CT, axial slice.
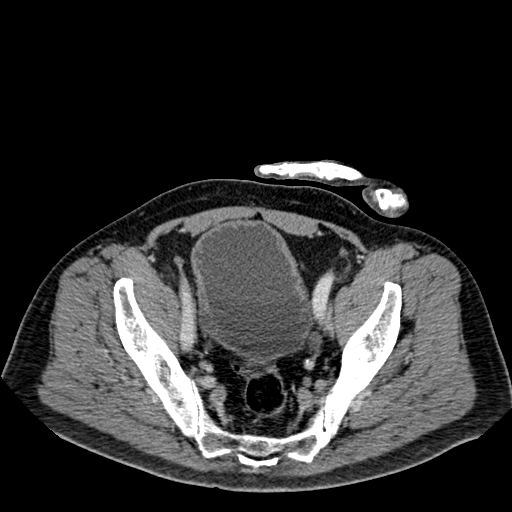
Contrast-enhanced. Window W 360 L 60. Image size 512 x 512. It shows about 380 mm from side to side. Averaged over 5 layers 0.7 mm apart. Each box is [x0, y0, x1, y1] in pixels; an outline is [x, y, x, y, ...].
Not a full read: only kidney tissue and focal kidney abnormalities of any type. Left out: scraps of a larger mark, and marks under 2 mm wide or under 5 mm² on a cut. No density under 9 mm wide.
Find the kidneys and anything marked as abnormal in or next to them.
The slice lies below the level of the kidney, by about 11 cm; no kidney tissue is cut.